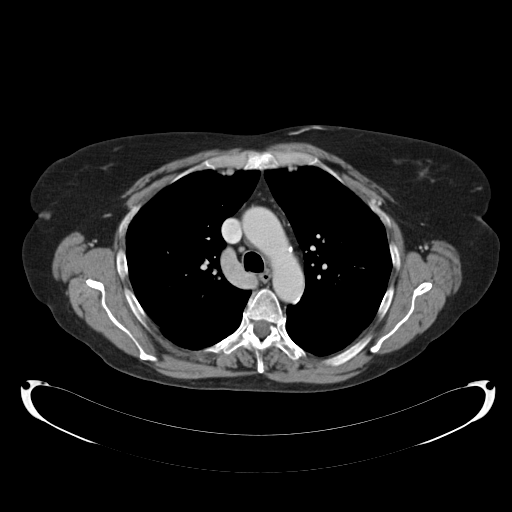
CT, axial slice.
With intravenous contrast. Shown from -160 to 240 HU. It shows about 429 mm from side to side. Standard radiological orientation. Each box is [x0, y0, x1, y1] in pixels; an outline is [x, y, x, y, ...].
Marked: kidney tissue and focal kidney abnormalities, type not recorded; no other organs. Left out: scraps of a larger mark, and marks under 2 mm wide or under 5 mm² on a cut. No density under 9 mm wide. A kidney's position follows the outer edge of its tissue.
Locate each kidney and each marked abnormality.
This slice is about 17 cm above the level of the kidney and shows no kidney.